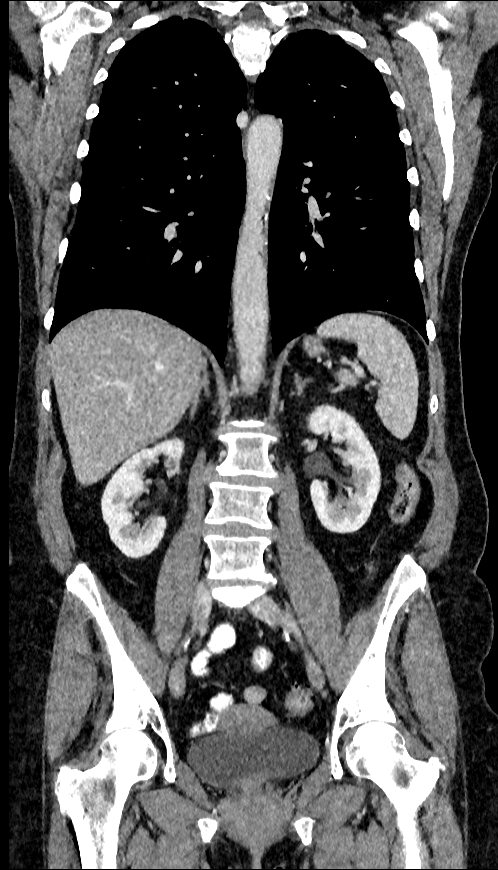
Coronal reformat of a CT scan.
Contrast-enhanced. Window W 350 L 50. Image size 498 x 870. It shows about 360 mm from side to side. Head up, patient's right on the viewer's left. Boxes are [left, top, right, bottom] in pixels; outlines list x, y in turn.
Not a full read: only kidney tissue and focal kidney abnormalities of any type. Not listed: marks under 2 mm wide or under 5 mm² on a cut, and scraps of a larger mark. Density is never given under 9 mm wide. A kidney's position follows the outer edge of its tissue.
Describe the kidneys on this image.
Right kidney tissue: outline [169, 440, 184, 444, 183, 453, 180, 455, 171, 455, 158, 452, 155, 455, 155, 461, 153, 465, 145, 471, 139, 473, 140, 489, 131, 502, 129, 508, 132, 517, 139, 523, 143, 523, 152, 517, 163, 518, 166, 521, 163, 536, 152, 552, 137, 558, 129, 557, 124, 554, 113, 542, 109, 534, 109, 526, 102, 515, 101, 500, 106, 489, 107, 482, 129, 459, 147, 448, 155, 448, 158, 444]. Left kidney tissue: outline [329, 407, 349, 415, 365, 433, 366, 438, 371, 445, 375, 457, 378, 461, 380, 471, 380, 484, 378, 488, 378, 494, 373, 501, 373, 506, 370, 515, 367, 521, 359, 529, 352, 533, 336, 533, 334, 531, 326, 529, 315, 509, 311, 498, 310, 487, 314, 480, 325, 481, 327, 484, 328, 494, 332, 498, 336, 499, 345, 499, 354, 484, 353, 471, 345, 463, 345, 454, 348, 454, 350, 452, 348, 443, 343, 440, 339, 440, 330, 432, 323, 432, 316, 434, 308, 428, 306, 420, 309, 416, 321, 408].
No focal abnormality is recorded in either kidney on this cut.